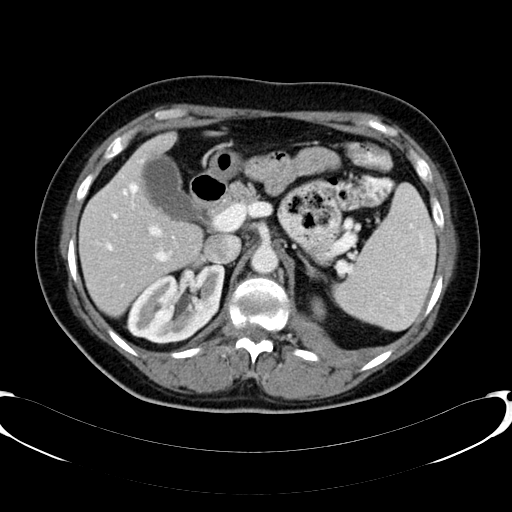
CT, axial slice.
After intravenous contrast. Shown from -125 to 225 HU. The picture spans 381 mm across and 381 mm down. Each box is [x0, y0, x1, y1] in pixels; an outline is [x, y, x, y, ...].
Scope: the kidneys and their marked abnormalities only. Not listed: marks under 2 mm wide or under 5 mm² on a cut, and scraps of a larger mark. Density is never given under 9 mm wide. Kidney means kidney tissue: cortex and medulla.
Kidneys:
Right kidney tissue: outline [213, 265, 221, 265, 225, 270, 224, 284, 221, 292, 221, 301, 213, 317, 197, 332, 177, 342, 167, 343, 153, 343, 153, 341, 134, 335, 131, 332, 131, 329, 128, 325, 130, 313, 136, 300, 150, 285, 165, 277, 175, 278, 178, 284, 178, 290, 172, 299, 172, 312, 173, 316, 176, 318, 200, 299, 201, 293, 197, 286, 197, 277, 202, 270], at the level of its interpolar region. Left kidney [311, 299, 326, 319].
No focal abnormality is recorded in either kidney on this cut.